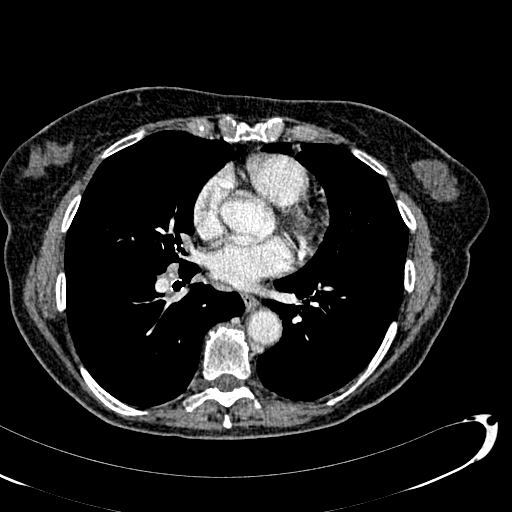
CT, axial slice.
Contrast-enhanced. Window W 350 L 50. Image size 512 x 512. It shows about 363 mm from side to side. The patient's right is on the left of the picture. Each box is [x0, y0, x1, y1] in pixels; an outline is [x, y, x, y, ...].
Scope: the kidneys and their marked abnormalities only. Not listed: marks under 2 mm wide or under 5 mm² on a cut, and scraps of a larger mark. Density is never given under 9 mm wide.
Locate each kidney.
No kidney is on this slice, which lies about 11 cm above the level of the kidneys.
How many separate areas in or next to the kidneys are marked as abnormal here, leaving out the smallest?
None.